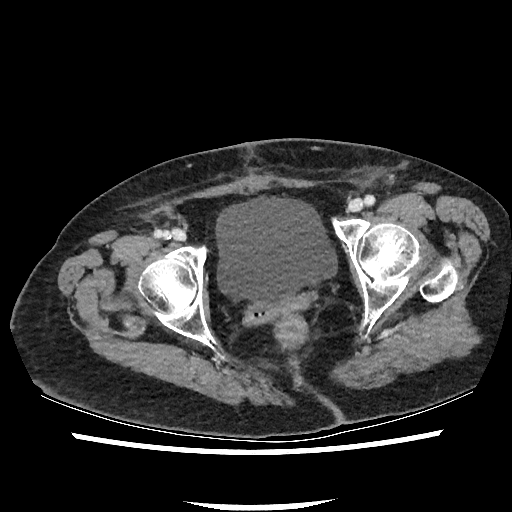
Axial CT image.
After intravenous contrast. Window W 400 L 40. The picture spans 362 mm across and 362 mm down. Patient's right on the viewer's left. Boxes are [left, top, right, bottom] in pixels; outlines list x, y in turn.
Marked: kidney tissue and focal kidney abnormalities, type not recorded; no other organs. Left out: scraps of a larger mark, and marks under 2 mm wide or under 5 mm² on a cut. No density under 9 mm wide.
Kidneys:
No kidney is on this slice, which lies about 15 cm below the level of the kidneys.